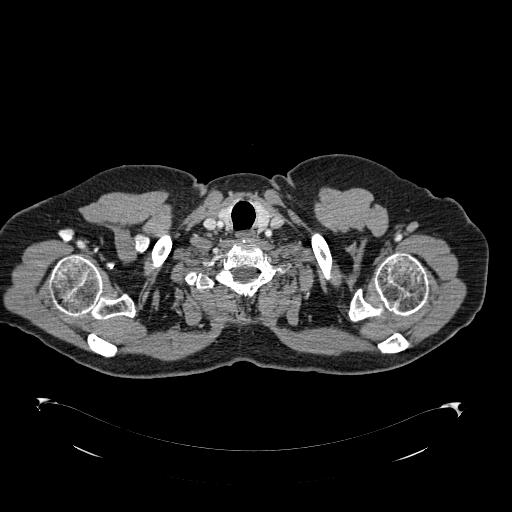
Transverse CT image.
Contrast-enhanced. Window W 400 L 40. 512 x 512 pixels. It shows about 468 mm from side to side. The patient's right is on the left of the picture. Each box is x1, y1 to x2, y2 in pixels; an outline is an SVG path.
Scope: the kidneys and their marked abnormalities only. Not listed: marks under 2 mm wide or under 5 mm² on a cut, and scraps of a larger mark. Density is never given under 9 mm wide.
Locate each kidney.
The slice lies above the level of the kidneys, by about 28 cm; no kidney tissue is cut.
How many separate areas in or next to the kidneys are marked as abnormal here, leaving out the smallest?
None.